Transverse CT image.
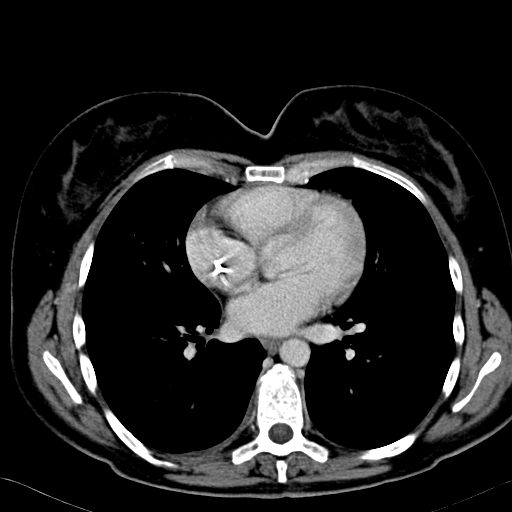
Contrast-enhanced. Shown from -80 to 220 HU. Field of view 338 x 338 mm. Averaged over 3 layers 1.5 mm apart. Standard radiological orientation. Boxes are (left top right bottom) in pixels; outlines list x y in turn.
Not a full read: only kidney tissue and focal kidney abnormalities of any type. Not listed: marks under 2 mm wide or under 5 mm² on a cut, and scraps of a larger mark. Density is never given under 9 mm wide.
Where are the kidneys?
No kidney is on this slice, which lies about 9 cm above the level of the kidneys.
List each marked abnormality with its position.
None.